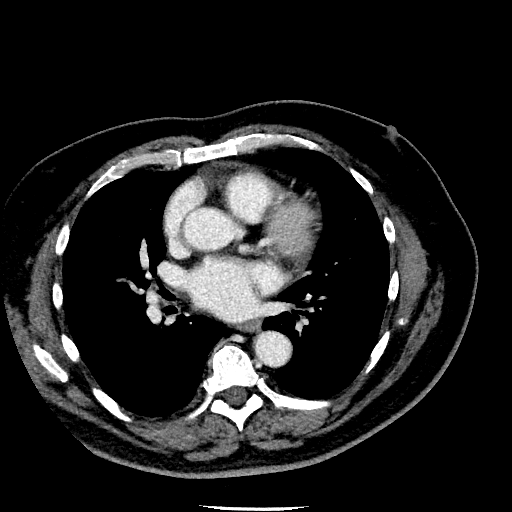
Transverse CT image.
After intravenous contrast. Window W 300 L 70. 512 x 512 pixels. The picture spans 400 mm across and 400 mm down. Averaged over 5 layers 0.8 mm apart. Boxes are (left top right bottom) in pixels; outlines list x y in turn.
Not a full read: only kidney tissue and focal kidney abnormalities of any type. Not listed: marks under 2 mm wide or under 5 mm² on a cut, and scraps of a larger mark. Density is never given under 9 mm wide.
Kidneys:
No kidney is on this slice, which lies roughly 10 cm above the level of the kidney.